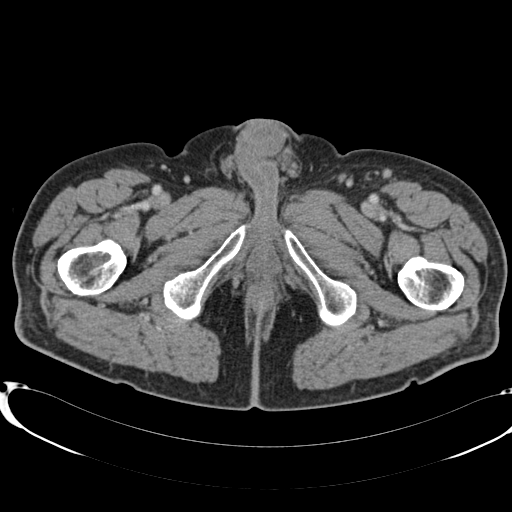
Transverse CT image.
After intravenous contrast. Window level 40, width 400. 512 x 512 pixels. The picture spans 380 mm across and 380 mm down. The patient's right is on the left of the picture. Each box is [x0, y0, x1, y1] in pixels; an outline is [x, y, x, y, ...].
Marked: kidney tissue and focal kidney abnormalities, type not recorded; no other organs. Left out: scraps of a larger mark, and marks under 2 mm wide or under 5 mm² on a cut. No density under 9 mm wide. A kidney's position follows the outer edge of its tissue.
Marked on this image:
This slice is roughly 20 cm below the level of the kidney and shows no kidney.